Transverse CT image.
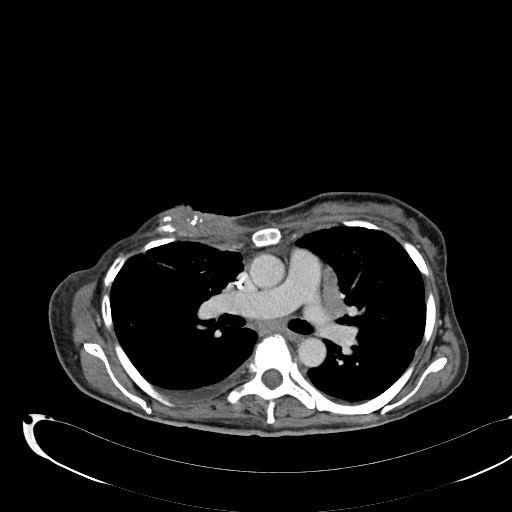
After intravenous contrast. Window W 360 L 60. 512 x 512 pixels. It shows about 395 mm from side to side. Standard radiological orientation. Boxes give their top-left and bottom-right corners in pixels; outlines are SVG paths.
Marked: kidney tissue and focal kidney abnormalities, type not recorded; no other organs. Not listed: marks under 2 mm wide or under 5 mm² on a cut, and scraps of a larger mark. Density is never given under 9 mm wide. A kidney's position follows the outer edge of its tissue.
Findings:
No kidney is on this slice, which lies roughly 12 cm above the level of the kidneys.